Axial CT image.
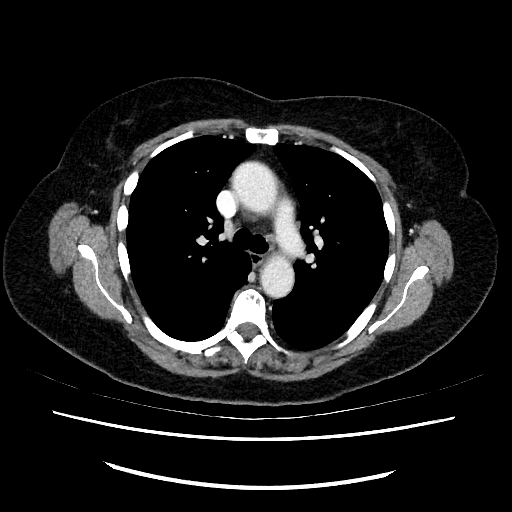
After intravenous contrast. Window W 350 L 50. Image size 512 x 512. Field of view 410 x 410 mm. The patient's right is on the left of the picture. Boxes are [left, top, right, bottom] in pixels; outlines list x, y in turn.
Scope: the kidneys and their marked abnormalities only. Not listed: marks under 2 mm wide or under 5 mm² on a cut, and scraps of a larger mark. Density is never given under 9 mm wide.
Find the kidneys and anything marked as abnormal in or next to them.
The slice lies above the level of the kidneys, by roughly 15 cm; no kidney tissue is cut.